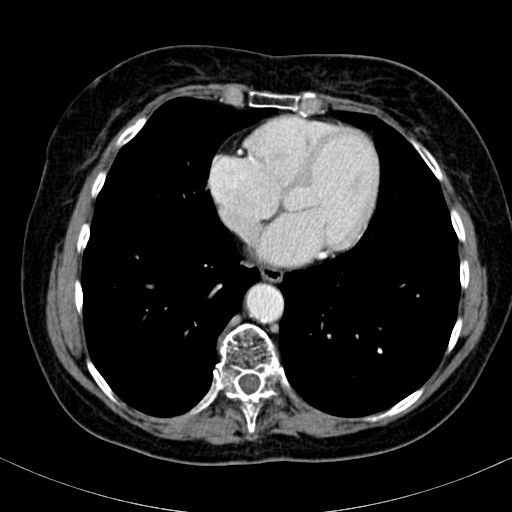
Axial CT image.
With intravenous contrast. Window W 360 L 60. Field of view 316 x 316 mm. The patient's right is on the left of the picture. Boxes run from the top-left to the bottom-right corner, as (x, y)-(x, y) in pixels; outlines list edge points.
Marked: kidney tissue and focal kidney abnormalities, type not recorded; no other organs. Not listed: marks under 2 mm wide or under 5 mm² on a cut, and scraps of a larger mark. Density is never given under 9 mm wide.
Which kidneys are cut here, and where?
This slice is about 3 cm above the level of the kidneys and shows no kidney.
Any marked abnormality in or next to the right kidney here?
No.
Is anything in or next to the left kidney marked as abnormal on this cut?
No.